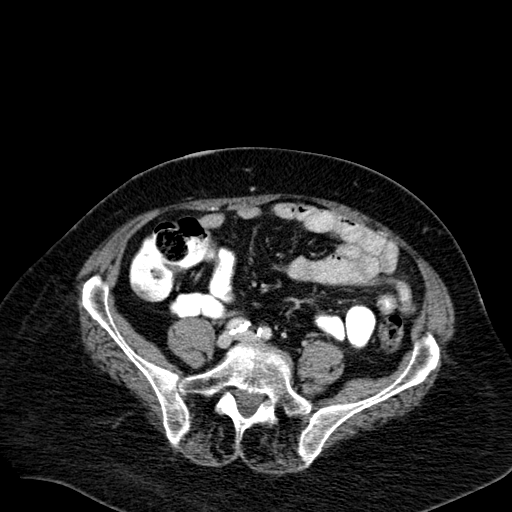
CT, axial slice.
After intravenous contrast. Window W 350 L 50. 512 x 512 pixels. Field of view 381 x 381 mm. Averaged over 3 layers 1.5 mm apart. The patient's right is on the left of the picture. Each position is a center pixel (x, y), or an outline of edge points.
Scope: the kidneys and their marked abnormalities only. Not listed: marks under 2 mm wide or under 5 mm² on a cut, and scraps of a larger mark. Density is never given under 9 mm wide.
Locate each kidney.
The slice lies below the level of the kidneys, by about 5 cm; no kidney tissue is cut.
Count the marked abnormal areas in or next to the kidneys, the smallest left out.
None.